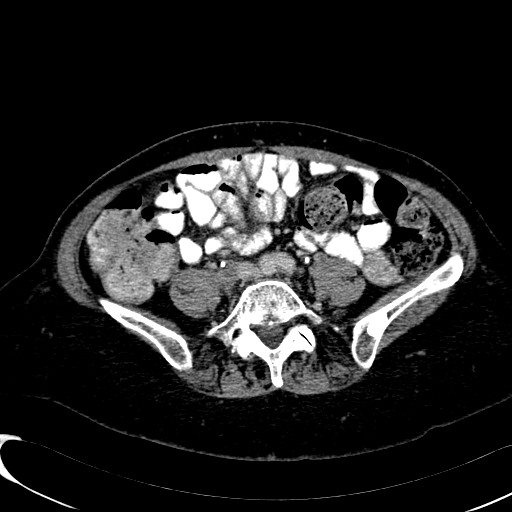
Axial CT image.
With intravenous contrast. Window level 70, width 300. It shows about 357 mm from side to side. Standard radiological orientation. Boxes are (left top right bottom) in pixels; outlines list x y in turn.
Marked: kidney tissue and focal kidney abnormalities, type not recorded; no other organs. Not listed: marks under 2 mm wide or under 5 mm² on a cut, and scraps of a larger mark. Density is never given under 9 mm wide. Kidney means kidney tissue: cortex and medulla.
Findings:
No kidney is on this slice, which lies about 4 cm below the level of the kidneys.